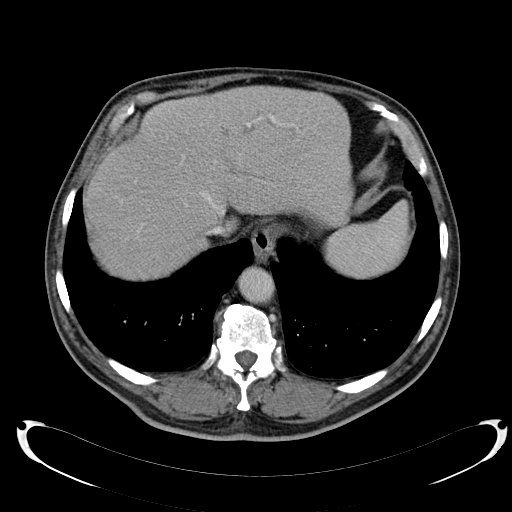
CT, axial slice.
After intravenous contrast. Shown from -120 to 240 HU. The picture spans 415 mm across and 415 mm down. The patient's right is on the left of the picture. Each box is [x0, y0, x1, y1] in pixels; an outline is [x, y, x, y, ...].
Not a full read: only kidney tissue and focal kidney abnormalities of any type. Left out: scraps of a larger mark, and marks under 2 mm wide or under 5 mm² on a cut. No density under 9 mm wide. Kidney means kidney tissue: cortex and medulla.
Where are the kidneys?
The slice lies above the level of the kidneys, by roughly 6 cm; no kidney tissue is cut.
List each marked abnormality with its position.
None.